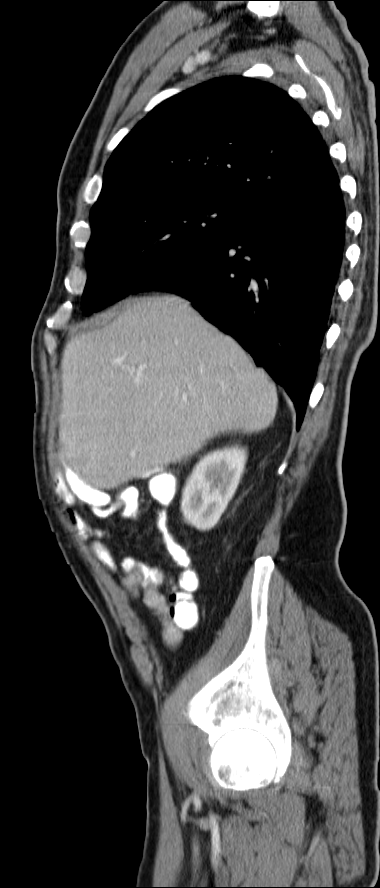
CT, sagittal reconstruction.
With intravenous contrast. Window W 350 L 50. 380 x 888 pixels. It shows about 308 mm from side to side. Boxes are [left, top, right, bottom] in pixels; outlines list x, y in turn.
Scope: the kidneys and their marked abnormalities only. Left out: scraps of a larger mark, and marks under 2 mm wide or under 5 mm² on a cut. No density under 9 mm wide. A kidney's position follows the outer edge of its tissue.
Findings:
Right kidney tissue: [179, 444, 247, 533].
No focal abnormality is marked in the right kidney on this image.